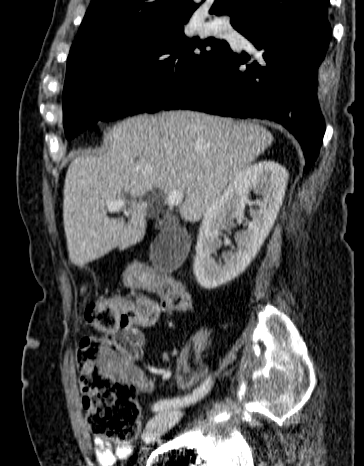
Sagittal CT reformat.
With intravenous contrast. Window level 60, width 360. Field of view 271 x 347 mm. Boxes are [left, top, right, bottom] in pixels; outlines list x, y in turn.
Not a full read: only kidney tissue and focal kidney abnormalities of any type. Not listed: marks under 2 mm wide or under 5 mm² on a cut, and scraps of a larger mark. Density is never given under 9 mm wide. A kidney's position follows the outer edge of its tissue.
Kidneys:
Right kidney tissue: outline [259, 161, 275, 161, 287, 170, 288, 183, 286, 187, 283, 205, 279, 211, 279, 214, 275, 219, 269, 234, 263, 241, 258, 254, 247, 267, 245, 272, 243, 272, 238, 278, 230, 282, 226, 282, 216, 288, 202, 288, 193, 274, 193, 268, 195, 246, 198, 239, 197, 234, 201, 227, 204, 214, 215, 203, 236, 177].
The right kidney shows no marked focal abnormality here.